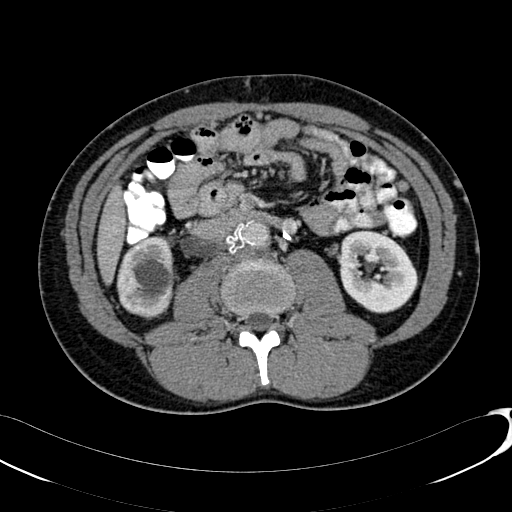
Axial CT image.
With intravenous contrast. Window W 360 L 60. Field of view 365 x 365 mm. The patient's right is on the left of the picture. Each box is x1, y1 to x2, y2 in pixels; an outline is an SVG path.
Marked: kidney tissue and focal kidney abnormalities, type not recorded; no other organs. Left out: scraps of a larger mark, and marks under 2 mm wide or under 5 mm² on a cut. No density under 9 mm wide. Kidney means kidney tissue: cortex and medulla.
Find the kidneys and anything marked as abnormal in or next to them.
Right kidney tissue: outline M156 237H159L162 240H166L172 256V297L166 311L158 317L149 318L135 314L127 310L123 306L119 299L118 276L120 267L127 252L133 246L143 243L146 239Z. Left kidney tissue: outline M355 231H373L374 233L383 234L384 236L391 238L395 243L400 245L410 258L412 266L417 272V288L412 293L410 299L398 309L387 311L386 313H377L376 311L366 309L362 304L359 303L357 300L353 299L346 292L344 284L342 283L341 279L342 243L344 242L346 236L354 233Z.
No focal abnormality is marked in either kidney on this image.